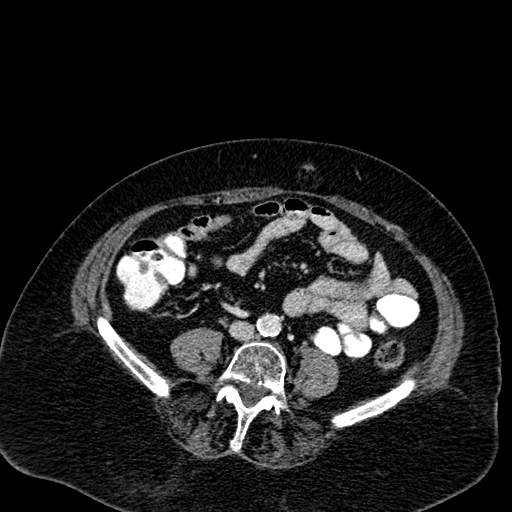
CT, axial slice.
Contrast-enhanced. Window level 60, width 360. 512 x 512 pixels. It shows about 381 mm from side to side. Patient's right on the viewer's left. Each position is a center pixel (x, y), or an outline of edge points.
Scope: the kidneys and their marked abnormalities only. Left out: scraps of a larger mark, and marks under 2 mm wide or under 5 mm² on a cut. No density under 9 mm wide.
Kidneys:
This slice is less than 3 cm below the level of the kidneys and shows no kidney.